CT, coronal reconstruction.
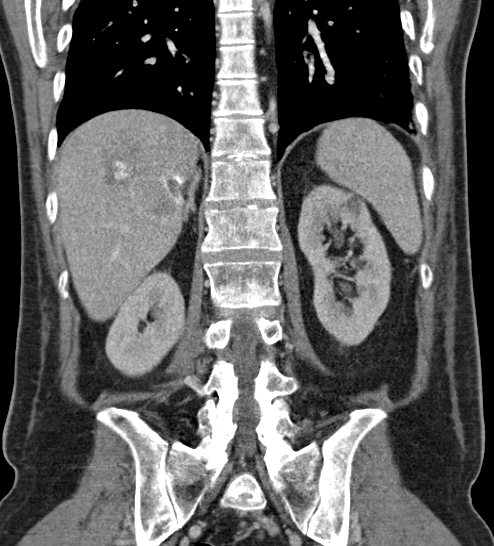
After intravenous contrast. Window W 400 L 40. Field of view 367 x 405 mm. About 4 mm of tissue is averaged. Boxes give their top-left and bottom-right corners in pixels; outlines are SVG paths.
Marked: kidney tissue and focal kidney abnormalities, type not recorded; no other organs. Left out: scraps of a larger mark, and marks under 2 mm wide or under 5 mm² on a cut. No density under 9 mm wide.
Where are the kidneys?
The right renal parenchyma is at x1=103 y1=270 x2=186 y2=376. Left kidney tissue: outline M325 185L339 188L350 195L348 201L343 205L349 211L358 214L360 212L361 203H365L368 215L384 241L391 268L389 300L386 310L376 322L371 334L359 345L348 346L341 343L327 331L320 320L314 307L313 300L316 283L315 272L311 267L306 255L301 249L298 241V226L303 203L313 189Z.
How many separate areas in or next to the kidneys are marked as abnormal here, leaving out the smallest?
One.
The left kidney has a lesion of 15 x 14 mm, lateral upper third, at x1=341 y1=194 x2=363 y2=215; about 15 HU inside, near water density, lower than the kidney tissue beside it (about 85 HU).
The right kidney shows no marked lesion here.